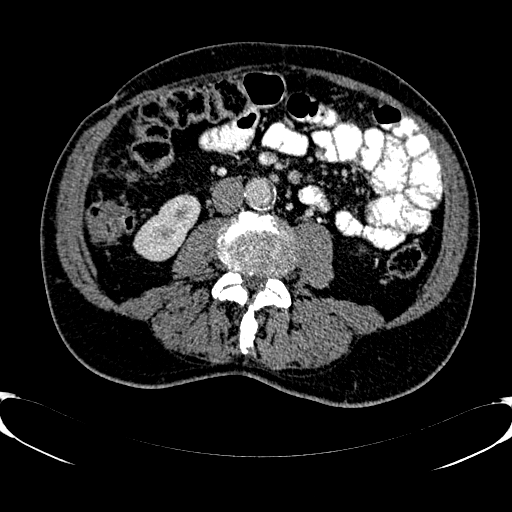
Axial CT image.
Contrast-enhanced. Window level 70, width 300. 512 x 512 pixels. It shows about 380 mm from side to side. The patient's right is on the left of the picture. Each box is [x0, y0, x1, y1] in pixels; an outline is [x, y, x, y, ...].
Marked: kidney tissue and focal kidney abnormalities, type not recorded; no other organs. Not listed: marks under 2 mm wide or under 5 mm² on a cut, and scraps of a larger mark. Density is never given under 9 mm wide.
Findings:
Right kidney [133, 193, 203, 263], at the level of its lower pole. Left kidney [354, 243, 369, 258].
No abnormality is recorded in either kidney on this cut.